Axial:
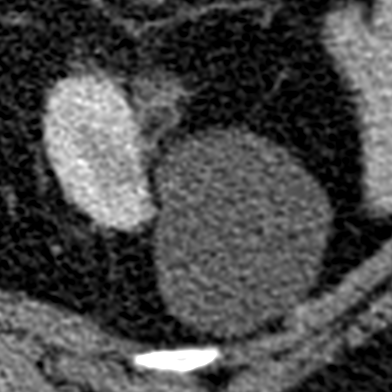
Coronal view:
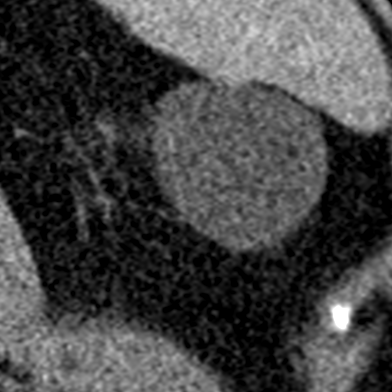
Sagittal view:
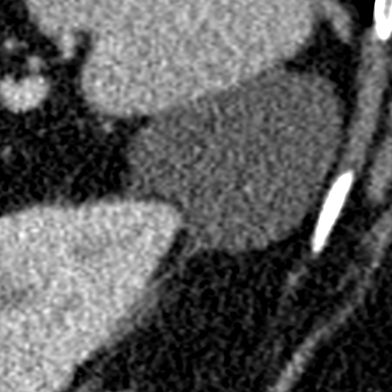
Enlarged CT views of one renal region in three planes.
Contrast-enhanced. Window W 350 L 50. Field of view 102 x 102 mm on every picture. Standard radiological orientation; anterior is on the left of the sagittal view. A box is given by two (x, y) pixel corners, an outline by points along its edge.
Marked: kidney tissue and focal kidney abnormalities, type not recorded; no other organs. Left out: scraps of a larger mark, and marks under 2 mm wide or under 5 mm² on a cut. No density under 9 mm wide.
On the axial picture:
Left kidney tissue: outline (74, 74) (105, 75) (116, 83) (132, 105) (146, 86) (167, 85) (176, 94) (176, 108) (161, 113) (142, 129) (142, 139) (146, 152) (145, 176) (151, 191) (152, 210) (148, 220) (133, 229) (110, 228) (104, 222) (76, 206) (69, 199) (54, 171) (53, 163) (47, 157) (47, 139) (44, 133) (44, 104) (47, 93) (55, 82) (69, 78).
- 53 mm lesion of the left kidney, posterolateral part, outline (227, 132) (252, 134) (266, 141) (272, 147) (285, 152) (313, 181) (329, 208) (326, 239) (320, 250) (316, 276) (302, 293) (301, 301) (288, 312) (273, 316) (252, 329) (237, 334) (201, 329) (186, 322) (171, 310) (169, 301) (162, 294) (160, 287) (159, 255) (156, 245) (159, 222) (155, 212) (162, 206) (162, 200) (158, 193) (157, 172) (159, 168) (164, 164) (170, 152) (188, 141) (204, 133) (218, 135); about 0 HU inside, near water density.
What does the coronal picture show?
No left kidney tissue is outlined on this cut, only the lesion.
48 mm lesion of the left kidney, outline (208, 79) (221, 79) (233, 85) (258, 79) (291, 91) (302, 100) (315, 118) (326, 150) (325, 171) (317, 198) (291, 231) (274, 245) (260, 251) (232, 250) (186, 221) (165, 186) (159, 171) (159, 161) (155, 152) (154, 119) (160, 112) (162, 102) (181, 84).
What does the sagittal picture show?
Left kidney (0, 195)-(182, 391) (partly outside the picture).
- 57 mm lesion of the left kidney, posterior part, outline (270, 68) (317, 75) (329, 85) (337, 113) (337, 141) (333, 160) (295, 223) (275, 240) (244, 251) (205, 248) (181, 226) (174, 208) (177, 203) (174, 198) (158, 194) (142, 194) (136, 191) (131, 156) (140, 133) (153, 122) (154, 114) (157, 111) (233, 87) (243, 79).
Axial (153, 130)-(331, 336), coronal (152, 77)-(328, 253) and sagittal (129, 66)-(339, 253) show the same lesion: left kidney, 45 mm wide, 53 mm deep and 47 mm tall on these cuts.